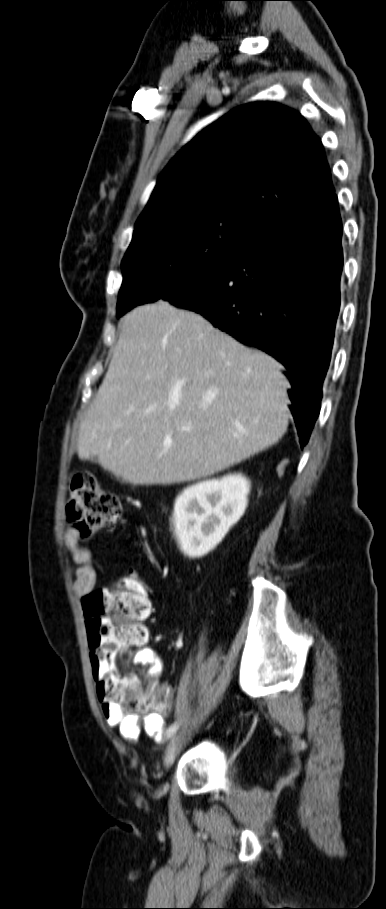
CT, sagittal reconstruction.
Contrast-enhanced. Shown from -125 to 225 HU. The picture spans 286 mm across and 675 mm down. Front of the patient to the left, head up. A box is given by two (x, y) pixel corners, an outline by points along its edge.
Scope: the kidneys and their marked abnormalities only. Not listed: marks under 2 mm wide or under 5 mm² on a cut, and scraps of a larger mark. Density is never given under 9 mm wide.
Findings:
Right kidney tissue: outline (232, 474) (239, 474) (243, 476) (248, 483) (249, 490) (246, 506) (240, 519) (208, 553) (200, 556) (189, 556) (185, 554) (174, 534) (173, 514) (175, 501) (179, 498) (184, 490) (194, 484).